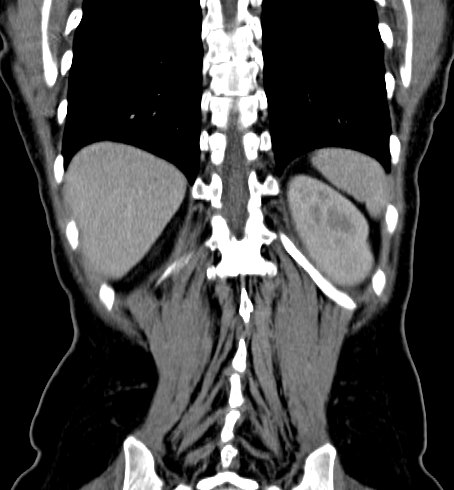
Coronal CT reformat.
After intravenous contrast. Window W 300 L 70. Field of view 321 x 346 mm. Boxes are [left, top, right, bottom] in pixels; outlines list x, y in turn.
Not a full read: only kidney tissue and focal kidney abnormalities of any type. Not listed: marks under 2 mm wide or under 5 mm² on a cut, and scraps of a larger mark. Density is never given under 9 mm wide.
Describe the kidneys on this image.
No right kidney on this image. The left renal parenchyma is at [286, 172, 374, 289].
No focal abnormality is marked in the left kidney on this image.